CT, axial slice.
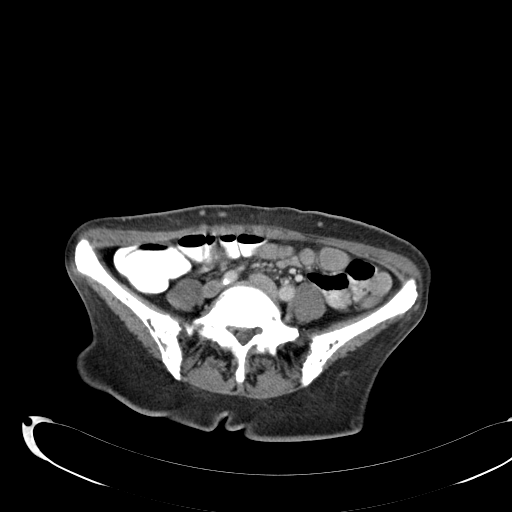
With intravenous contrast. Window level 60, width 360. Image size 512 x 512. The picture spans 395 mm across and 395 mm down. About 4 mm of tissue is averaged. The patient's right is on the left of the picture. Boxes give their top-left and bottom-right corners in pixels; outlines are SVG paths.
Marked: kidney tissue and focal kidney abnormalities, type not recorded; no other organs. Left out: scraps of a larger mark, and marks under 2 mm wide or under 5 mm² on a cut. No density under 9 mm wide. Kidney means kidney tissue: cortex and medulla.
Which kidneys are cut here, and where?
This slice is less than 3 cm below the level of the kidneys and shows no kidney.
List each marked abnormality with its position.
None.